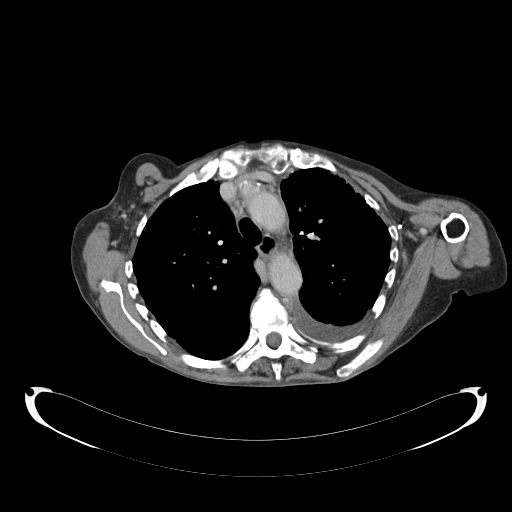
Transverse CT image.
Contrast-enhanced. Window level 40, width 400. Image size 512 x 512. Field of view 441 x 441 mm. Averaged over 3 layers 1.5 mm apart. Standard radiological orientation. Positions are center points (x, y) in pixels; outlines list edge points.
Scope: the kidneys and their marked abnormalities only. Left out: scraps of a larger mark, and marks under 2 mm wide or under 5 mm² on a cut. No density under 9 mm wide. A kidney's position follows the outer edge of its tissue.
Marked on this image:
No kidney is on this slice, which lies roughly 15 cm above the level of the kidneys.